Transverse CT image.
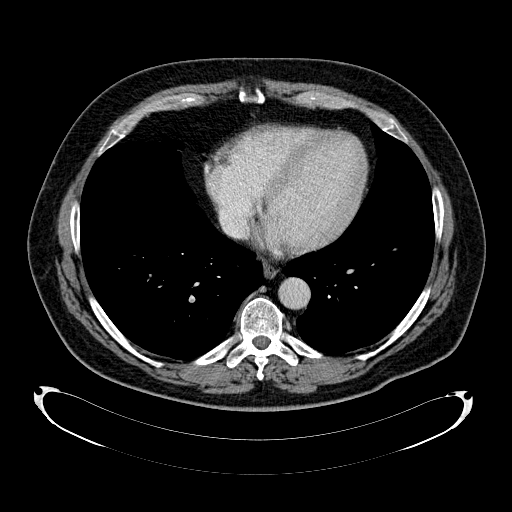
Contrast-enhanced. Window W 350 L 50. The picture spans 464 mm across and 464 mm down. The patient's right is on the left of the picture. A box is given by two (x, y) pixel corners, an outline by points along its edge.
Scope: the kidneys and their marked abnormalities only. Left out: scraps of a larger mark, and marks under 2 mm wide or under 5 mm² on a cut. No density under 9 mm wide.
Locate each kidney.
This slice is about 9 cm above the level of the kidneys and shows no kidney.
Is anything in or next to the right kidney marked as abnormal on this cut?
No.
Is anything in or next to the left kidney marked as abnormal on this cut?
No.